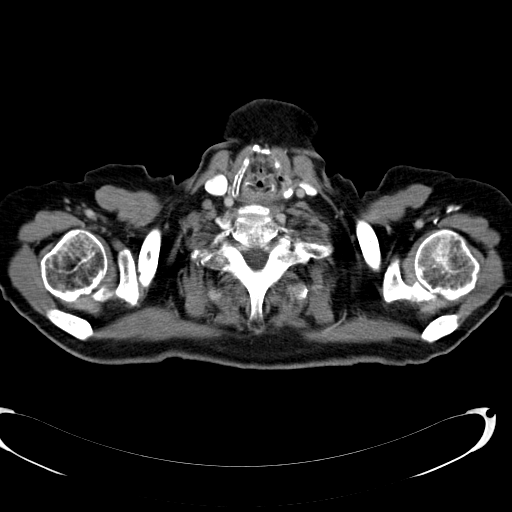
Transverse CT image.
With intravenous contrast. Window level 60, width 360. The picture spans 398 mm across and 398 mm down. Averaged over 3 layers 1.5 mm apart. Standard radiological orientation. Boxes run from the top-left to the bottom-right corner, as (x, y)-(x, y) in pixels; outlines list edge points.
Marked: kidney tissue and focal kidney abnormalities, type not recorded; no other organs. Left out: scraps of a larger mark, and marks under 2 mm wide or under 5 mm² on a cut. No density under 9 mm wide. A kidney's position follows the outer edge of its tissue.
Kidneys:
No kidney is on this slice, which lies roughly 26 cm above the level of the kidneys.